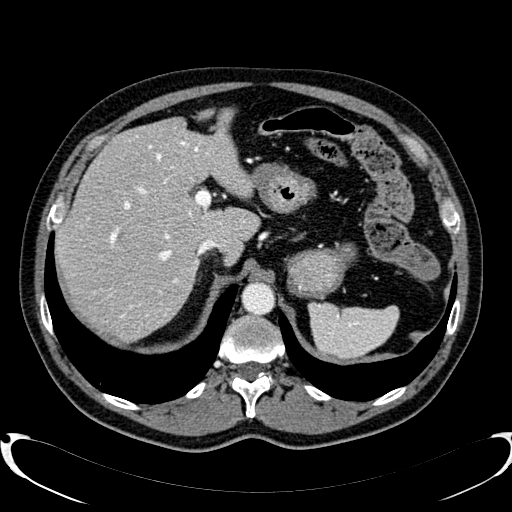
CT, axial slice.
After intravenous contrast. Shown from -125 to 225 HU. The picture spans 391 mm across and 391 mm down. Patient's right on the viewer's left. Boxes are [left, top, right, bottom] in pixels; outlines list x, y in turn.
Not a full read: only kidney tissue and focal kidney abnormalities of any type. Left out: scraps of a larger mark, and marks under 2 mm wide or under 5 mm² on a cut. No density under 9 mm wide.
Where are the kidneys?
No kidney is on this slice, which lies roughly 3 cm above the level of the kidney.
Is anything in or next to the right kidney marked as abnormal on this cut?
No.
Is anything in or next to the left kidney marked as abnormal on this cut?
No.